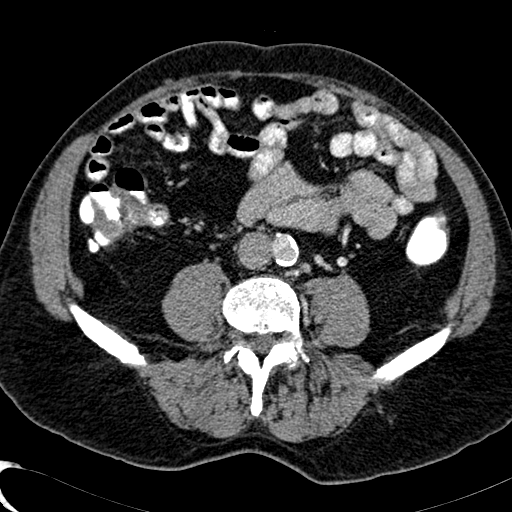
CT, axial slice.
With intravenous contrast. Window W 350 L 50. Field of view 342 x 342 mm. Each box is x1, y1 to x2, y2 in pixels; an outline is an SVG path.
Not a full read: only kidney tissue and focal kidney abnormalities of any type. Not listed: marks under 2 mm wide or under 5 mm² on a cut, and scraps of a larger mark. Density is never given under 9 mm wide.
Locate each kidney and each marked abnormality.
No kidney is on this slice, which lies less than 3 cm below the level of the kidneys.